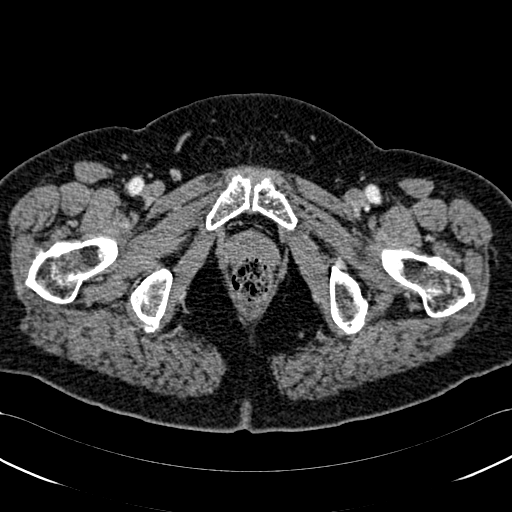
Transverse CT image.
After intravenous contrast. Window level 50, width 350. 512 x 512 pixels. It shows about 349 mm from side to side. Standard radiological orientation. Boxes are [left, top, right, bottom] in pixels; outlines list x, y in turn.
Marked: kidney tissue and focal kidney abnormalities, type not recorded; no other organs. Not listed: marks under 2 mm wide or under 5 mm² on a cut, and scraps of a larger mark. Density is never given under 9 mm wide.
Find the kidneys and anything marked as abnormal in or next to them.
This slice is about 18 cm below the level of the kidneys and shows no kidney.